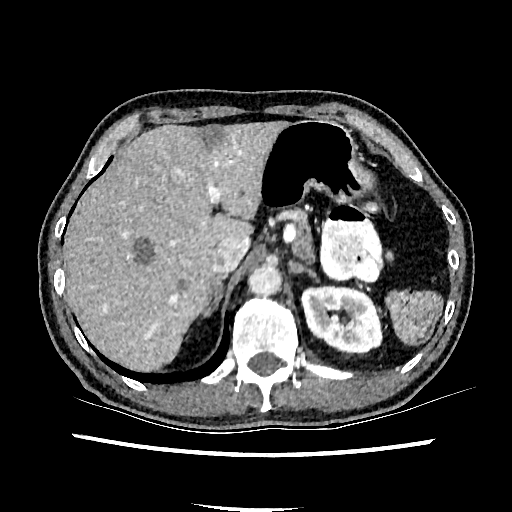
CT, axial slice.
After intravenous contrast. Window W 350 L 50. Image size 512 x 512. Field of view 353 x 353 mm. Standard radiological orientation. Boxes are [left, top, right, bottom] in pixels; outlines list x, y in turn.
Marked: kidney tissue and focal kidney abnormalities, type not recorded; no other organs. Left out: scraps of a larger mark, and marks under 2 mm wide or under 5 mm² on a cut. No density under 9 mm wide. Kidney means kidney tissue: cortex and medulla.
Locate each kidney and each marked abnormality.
No right kidney on this image. Left kidney tissue: [300, 284, 383, 355].
No lesion is recorded in the left kidney on this cut.